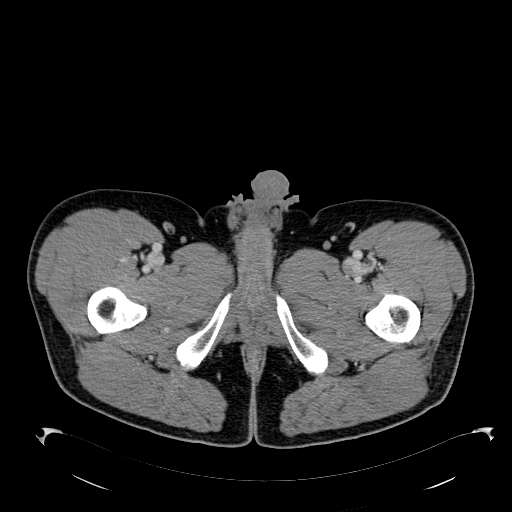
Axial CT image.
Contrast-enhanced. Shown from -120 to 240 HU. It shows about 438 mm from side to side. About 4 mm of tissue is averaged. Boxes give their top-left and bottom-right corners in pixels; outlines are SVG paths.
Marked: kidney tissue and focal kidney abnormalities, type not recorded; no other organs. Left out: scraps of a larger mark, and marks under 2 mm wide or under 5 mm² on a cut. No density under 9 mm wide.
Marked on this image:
No kidney is on this slice, which lies about 23 cm below the level of the kidneys.